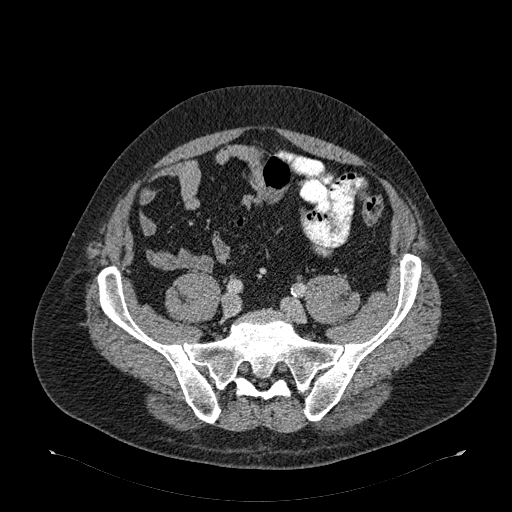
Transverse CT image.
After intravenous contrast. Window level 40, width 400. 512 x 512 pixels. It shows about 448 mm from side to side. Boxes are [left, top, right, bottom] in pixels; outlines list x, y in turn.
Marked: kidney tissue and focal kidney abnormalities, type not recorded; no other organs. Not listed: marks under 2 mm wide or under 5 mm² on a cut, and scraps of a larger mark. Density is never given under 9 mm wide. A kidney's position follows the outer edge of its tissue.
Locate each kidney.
This slice is about 10 cm below the level of the kidneys and shows no kidney.
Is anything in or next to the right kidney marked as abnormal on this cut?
No.
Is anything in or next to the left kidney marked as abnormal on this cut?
No.